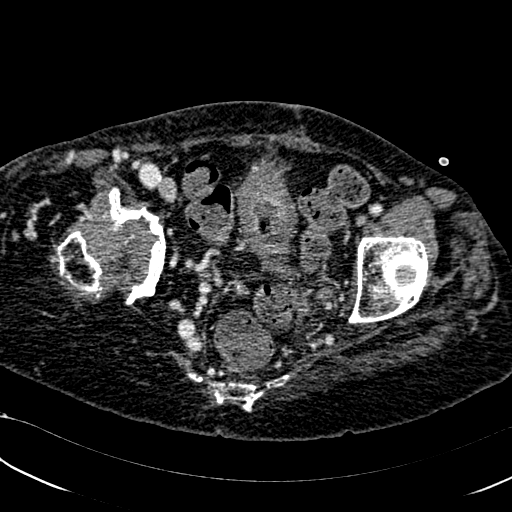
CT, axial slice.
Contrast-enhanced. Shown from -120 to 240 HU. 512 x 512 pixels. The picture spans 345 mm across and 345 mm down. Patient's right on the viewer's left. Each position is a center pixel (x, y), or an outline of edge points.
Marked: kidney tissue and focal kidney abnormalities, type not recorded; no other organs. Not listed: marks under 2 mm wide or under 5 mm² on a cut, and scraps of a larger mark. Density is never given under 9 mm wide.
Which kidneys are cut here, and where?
No kidney is on this slice, which lies roughly 15 cm below the level of the kidney.
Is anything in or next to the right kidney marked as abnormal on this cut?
No.
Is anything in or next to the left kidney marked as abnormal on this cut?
No.